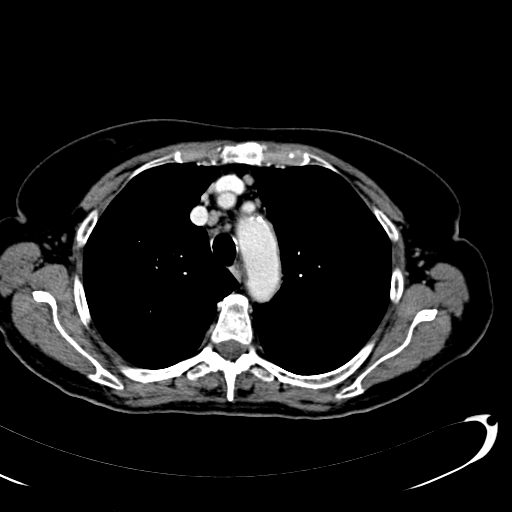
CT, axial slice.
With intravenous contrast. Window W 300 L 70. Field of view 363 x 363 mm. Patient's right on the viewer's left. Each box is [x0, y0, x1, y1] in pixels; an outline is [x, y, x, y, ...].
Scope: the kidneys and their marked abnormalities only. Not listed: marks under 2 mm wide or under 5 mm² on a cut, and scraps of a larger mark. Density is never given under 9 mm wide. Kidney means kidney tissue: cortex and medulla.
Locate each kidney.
This slice is about 20 cm above the level of the kidneys and shows no kidney.
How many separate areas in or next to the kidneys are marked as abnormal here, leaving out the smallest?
None.